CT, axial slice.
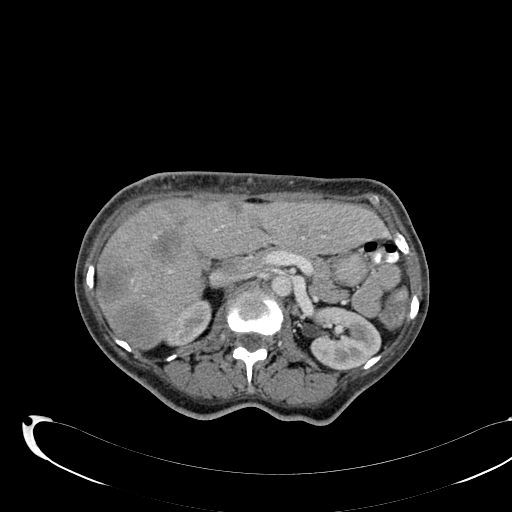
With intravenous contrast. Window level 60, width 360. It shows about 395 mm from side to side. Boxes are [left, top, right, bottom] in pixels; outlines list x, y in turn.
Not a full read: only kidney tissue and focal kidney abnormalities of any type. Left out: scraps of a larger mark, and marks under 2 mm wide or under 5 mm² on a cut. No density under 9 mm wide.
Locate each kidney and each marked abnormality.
Right kidney tissue: [163, 300, 213, 348], cut through its upper pole. Left kidney [309, 305, 382, 370]; the slice crosses its interpolar region.
No lesion is recorded in either kidney on this cut.